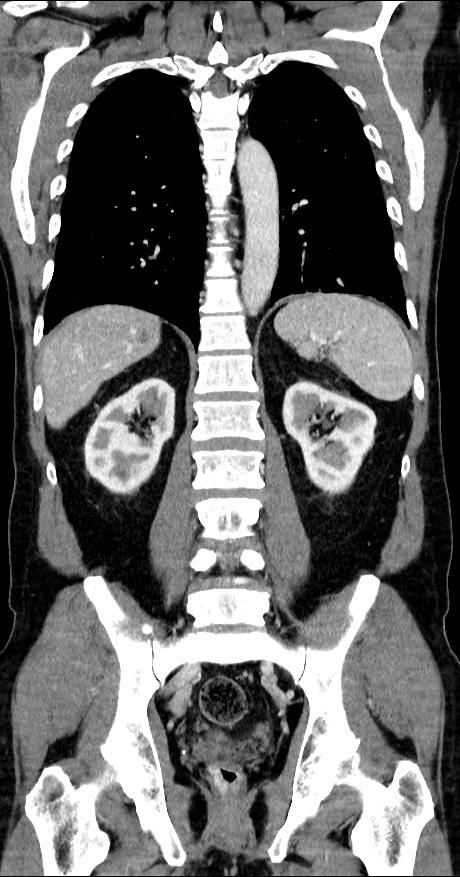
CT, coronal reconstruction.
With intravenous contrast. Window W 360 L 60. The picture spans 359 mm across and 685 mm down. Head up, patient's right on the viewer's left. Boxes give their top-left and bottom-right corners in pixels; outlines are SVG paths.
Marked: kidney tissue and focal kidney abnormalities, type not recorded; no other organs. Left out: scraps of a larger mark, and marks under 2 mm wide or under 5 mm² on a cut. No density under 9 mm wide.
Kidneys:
The right renal parenchyma is at x1=83 y1=376 x2=177 y2=495. The left renal parenchyma is at x1=281 y1=378 x2=378 y2=495.
No lesion is recorded in either kidney on this cut.